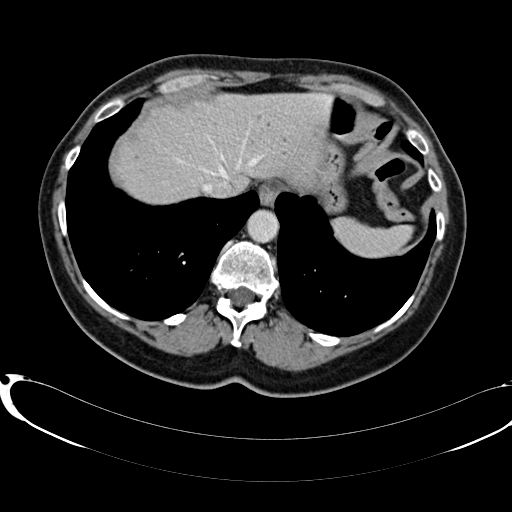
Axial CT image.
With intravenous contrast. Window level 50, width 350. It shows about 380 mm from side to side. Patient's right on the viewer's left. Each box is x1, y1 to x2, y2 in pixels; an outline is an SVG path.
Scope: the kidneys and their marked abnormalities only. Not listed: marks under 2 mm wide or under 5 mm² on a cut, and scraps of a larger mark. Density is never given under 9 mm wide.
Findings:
This slice is about 5 cm above the level of the kidneys and shows no kidney.